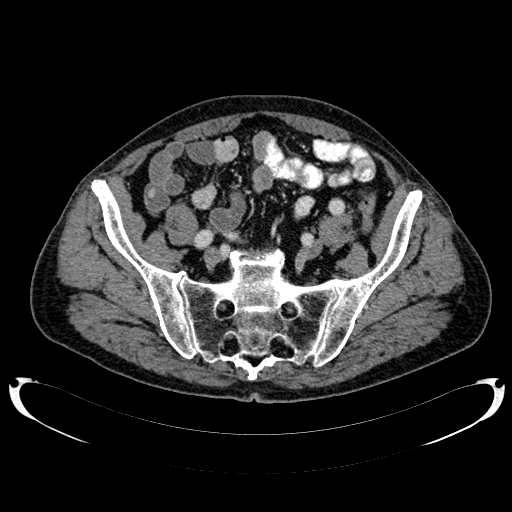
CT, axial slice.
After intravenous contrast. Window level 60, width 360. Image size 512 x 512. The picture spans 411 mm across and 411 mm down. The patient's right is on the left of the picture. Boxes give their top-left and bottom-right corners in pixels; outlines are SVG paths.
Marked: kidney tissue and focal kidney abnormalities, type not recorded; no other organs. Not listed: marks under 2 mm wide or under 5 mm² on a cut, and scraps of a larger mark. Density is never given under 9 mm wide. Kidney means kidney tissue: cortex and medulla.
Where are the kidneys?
This slice is roughly 7 cm below the level of the kidneys and shows no kidney.
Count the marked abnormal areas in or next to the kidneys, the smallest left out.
None.